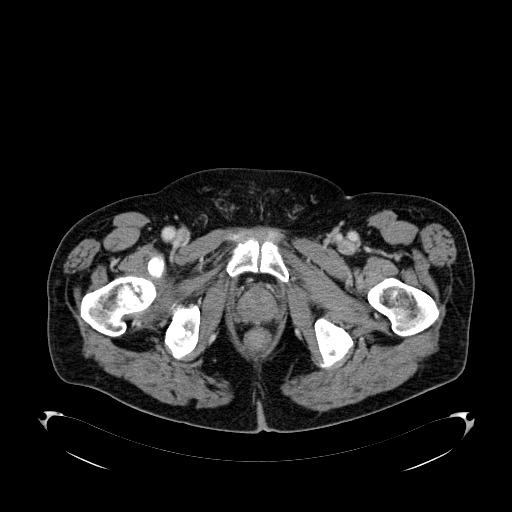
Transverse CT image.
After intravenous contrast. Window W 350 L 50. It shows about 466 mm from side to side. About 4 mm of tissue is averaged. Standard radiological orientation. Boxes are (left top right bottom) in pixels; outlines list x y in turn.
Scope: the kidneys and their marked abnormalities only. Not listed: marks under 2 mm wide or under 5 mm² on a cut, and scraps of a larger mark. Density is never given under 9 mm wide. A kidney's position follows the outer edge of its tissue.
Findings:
This slice is roughly 24 cm below the level of the kidneys and shows no kidney.